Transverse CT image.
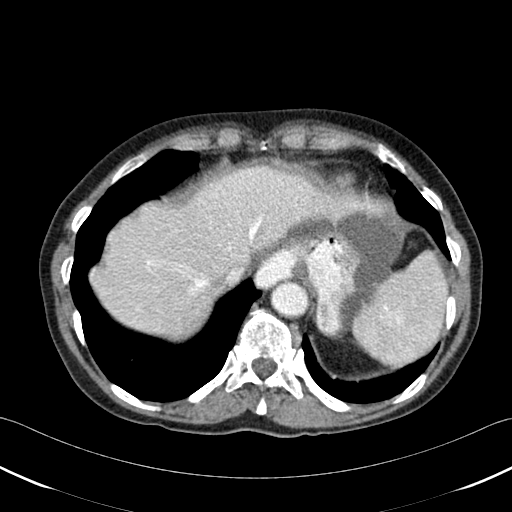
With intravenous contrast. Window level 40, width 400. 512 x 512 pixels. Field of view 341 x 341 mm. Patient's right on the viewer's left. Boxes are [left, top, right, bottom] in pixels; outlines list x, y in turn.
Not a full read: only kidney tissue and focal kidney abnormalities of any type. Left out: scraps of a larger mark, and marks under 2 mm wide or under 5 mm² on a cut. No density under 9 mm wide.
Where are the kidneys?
The slice lies above the level of the kidneys, by less than 3 cm; no kidney tissue is cut.
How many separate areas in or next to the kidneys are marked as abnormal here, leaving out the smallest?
None.